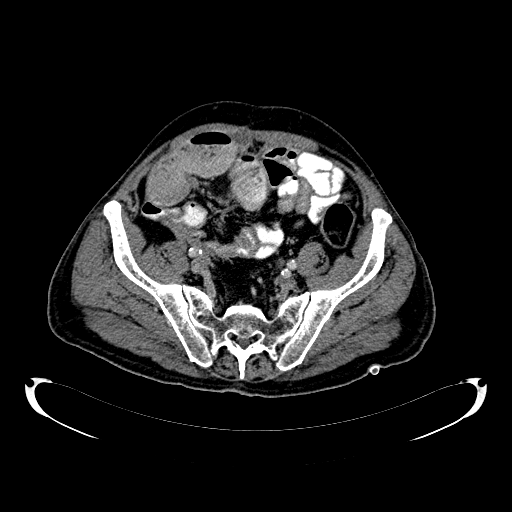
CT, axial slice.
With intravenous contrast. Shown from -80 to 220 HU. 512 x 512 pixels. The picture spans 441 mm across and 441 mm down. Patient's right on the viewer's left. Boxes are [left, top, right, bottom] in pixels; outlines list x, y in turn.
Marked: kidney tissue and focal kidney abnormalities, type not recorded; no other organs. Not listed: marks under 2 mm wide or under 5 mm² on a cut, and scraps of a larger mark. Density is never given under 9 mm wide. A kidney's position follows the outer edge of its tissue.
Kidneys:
No kidney is on this slice, which lies about 5 cm below the level of the kidneys.